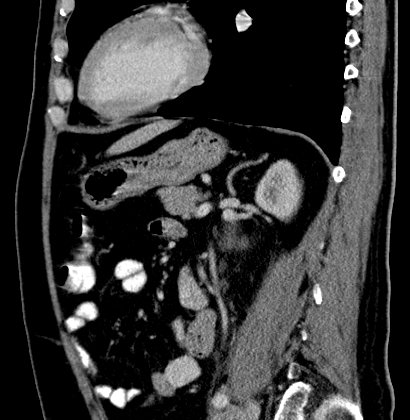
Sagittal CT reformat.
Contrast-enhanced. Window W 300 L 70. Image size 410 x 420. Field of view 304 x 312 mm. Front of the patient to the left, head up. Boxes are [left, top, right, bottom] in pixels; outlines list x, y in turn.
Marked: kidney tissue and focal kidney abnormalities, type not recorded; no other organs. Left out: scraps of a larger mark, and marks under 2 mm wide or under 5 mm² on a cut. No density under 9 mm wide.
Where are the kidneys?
Left kidney tissue: outline [279, 160, 287, 160, 294, 165, 303, 184, 299, 209, 292, 219, 287, 222, 262, 210, 255, 201, 258, 184, 270, 166].
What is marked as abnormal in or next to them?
No lesion is recorded in the left kidney on this cut.